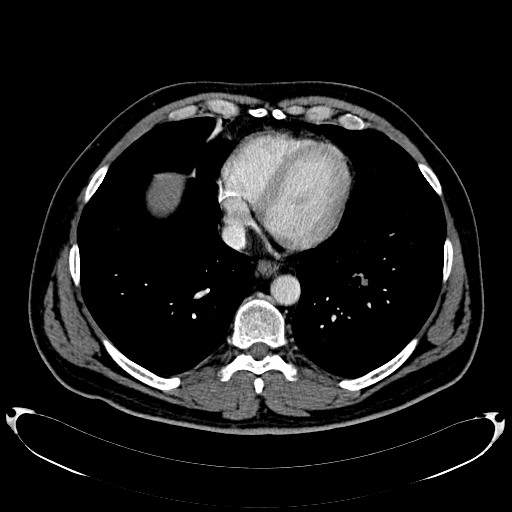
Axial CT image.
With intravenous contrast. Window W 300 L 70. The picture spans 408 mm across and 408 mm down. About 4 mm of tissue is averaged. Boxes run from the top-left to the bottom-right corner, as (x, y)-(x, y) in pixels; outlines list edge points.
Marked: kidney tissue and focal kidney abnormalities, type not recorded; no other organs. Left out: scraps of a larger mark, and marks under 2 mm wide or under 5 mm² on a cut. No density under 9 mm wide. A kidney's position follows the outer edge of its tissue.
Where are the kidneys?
The slice lies above the level of the kidneys, by about 11 cm; no kidney tissue is cut.
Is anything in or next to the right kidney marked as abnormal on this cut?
No.
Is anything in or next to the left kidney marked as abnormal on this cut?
No.